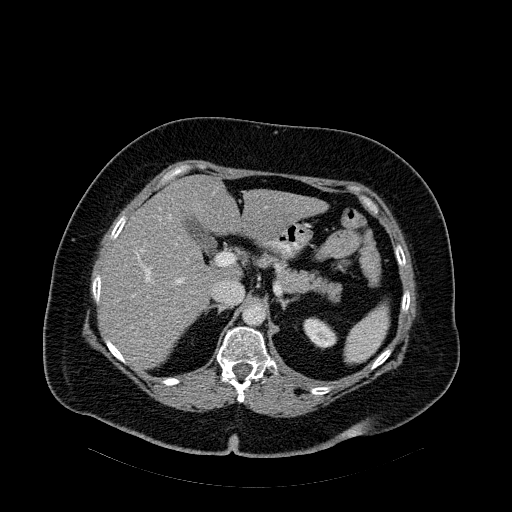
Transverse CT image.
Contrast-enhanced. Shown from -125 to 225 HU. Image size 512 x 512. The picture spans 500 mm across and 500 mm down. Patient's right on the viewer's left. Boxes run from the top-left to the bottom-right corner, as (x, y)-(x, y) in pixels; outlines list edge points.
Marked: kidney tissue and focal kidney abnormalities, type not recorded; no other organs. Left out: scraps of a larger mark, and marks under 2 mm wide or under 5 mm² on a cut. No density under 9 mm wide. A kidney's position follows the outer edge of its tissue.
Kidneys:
The right kidney is not seen on this cut. The left renal parenchyma is at (303, 318)-(338, 349); the slice crosses its upper third.
No lesion is recorded in the left kidney on this cut.